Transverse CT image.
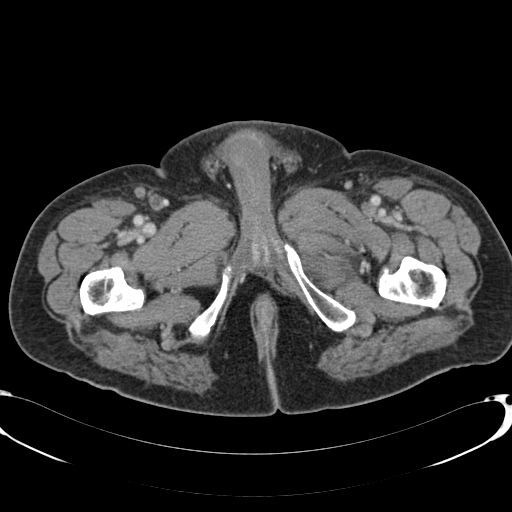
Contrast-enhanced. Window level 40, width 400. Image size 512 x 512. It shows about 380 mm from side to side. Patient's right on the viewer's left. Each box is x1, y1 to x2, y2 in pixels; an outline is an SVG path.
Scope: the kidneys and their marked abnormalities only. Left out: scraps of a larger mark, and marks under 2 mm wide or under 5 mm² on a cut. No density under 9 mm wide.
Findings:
The slice lies below the level of the kidneys, by about 24 cm; no kidney tissue is cut.